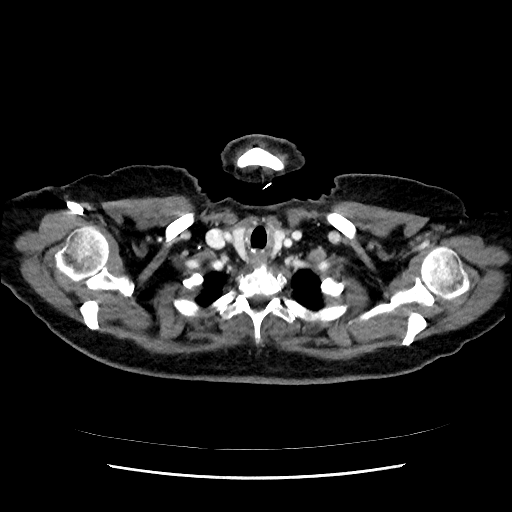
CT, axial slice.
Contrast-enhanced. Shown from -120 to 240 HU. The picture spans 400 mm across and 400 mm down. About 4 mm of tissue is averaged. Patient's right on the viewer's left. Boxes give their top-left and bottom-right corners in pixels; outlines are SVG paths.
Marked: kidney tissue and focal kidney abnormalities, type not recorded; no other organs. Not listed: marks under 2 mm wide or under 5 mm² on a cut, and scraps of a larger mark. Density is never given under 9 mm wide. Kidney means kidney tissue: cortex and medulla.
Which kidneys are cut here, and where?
The slice lies above the level of the kidneys, by about 21 cm; no kidney tissue is cut.
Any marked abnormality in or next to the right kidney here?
No.
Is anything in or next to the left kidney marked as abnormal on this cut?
No.